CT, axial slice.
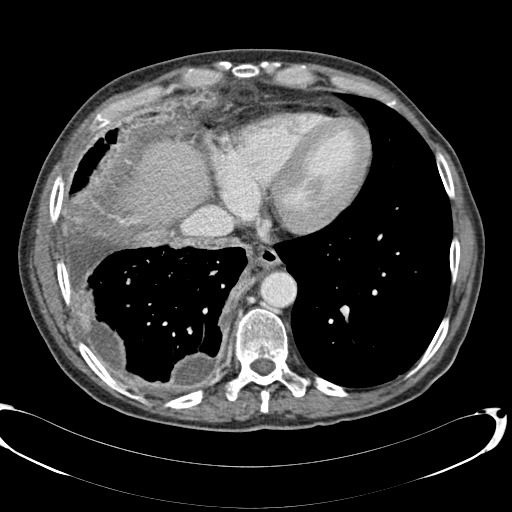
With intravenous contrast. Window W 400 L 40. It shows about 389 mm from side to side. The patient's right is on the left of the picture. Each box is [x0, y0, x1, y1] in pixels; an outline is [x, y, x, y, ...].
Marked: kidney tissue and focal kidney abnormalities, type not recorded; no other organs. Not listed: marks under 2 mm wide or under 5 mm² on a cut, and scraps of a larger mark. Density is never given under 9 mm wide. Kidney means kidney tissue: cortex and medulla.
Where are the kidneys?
This slice is roughly 7 cm above the level of the kidney and shows no kidney.
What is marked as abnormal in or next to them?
None.